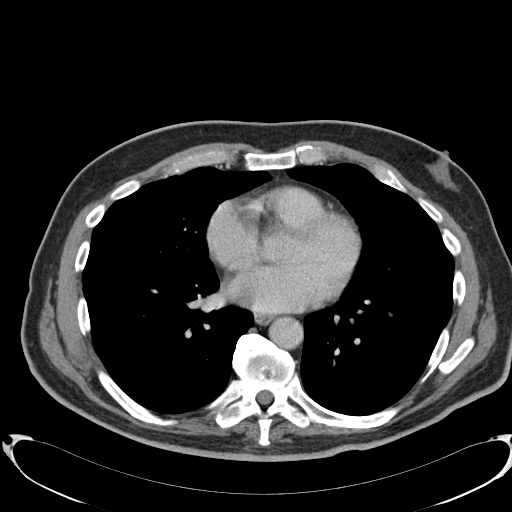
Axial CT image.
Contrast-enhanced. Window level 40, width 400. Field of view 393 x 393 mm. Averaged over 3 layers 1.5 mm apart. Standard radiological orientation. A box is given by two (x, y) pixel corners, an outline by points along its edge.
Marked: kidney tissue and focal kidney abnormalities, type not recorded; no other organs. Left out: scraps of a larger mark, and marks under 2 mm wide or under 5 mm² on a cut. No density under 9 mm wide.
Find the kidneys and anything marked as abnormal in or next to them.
This slice is about 12 cm above the level of the kidneys and shows no kidney.